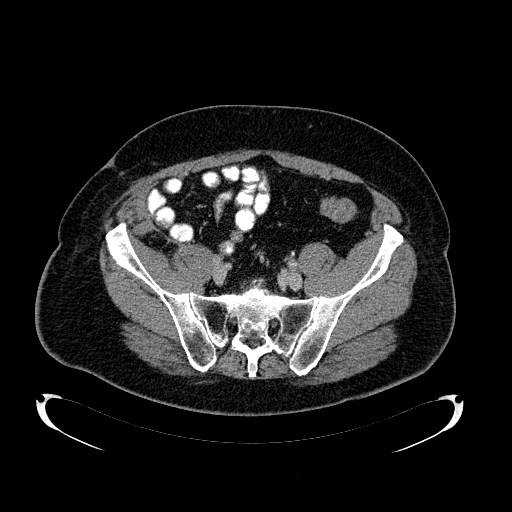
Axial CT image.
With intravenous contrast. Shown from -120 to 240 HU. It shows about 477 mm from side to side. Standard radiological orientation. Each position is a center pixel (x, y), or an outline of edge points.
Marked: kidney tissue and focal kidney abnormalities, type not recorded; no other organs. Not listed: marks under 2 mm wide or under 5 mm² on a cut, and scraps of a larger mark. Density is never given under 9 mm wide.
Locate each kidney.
This slice is roughly 11 cm below the level of the kidneys and shows no kidney.
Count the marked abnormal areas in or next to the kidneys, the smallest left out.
None.